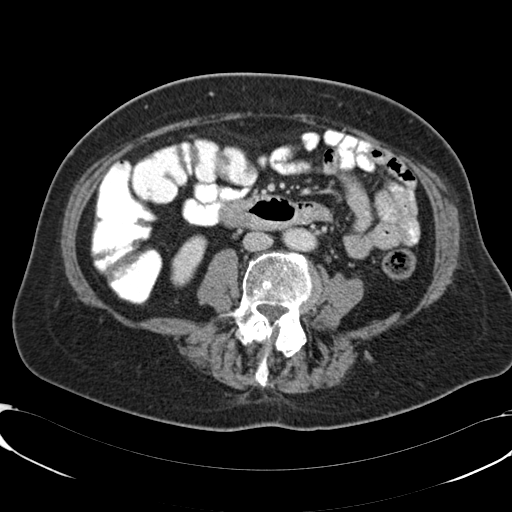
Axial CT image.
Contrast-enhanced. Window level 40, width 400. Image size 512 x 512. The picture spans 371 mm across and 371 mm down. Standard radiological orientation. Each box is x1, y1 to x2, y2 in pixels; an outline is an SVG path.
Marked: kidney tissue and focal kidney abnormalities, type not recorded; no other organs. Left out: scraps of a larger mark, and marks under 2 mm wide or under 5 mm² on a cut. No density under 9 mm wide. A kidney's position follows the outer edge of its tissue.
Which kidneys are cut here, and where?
Right kidney tissue: x1=169 y1=234 x2=208 y2=287; the slice crosses its lower third. No left kidney on this image.
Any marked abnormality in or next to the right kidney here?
No. No focal abnormality is marked in the right kidney on this image.
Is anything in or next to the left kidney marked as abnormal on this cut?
No.